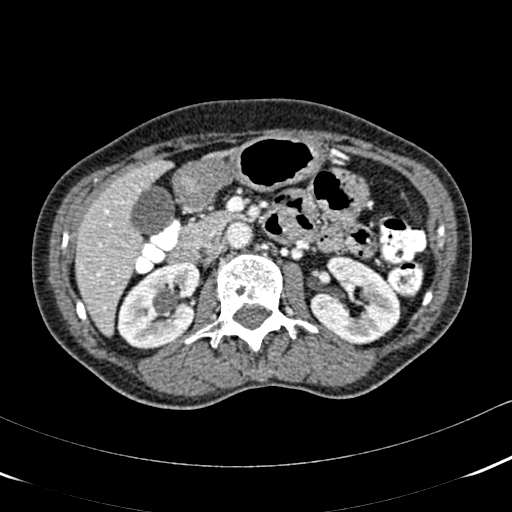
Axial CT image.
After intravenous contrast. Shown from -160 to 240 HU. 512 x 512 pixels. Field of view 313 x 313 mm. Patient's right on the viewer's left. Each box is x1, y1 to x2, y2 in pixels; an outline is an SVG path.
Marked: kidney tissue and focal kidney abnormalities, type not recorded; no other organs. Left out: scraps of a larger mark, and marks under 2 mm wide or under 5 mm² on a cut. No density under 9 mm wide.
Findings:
Right kidney tissue: outline M182 263L193 264L199 270V282L196 289L190 296H183L181 286H166L164 289H161L156 293L153 299V305L158 313L156 318L158 320H163L164 318L170 316L179 306H190L193 312L192 321L181 335L169 343L152 349L140 348L131 345L122 338L118 329L120 309L123 306V303L129 294L151 273L165 266Z. Left kidney tissue: x1=309 y1=255 x2=402 y2=346.
[{"finding": "focal abnormality", "kidney": "right", "size": "17 x 15 mm", "density": "mean about 20 HU, hypodense to the adjacent parenchyma (155 HU)", "location": "outline M160 289H171L179 296V302L175 309L172 312L167 314H158L153 306V298L156 292Z"}]
The left kidney shows no marked focal abnormality here.